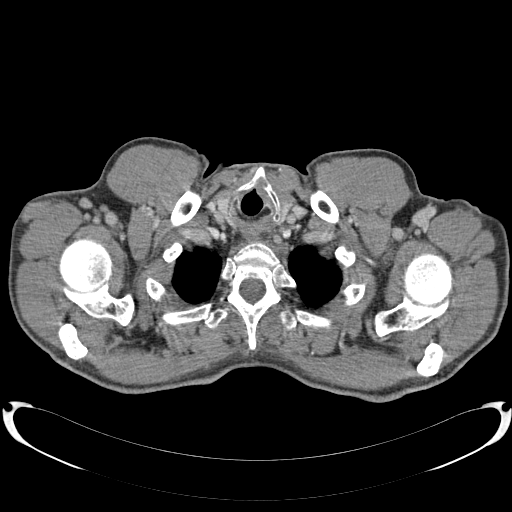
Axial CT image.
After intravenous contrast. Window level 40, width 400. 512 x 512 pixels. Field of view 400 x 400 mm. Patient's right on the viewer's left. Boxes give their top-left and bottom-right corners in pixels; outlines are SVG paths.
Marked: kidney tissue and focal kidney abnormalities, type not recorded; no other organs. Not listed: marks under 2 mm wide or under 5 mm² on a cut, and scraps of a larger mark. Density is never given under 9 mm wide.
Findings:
This slice is about 21 cm above the level of the kidneys and shows no kidney.